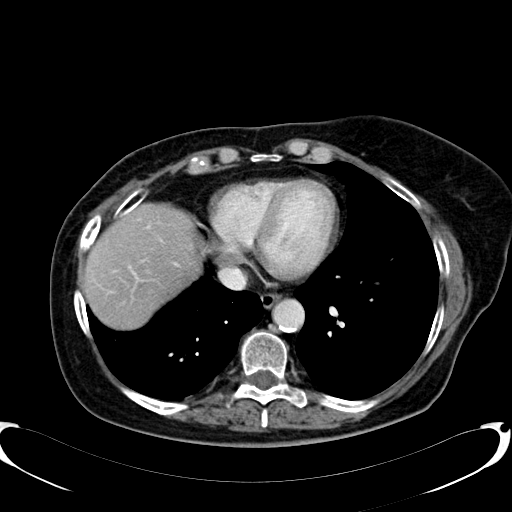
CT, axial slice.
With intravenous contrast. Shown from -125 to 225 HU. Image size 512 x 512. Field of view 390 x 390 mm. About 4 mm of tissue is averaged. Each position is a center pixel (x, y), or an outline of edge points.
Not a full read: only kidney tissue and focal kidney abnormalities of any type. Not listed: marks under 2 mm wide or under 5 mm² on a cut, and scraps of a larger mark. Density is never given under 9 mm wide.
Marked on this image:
No kidney is on this slice, which lies roughly 8 cm above the level of the kidney.